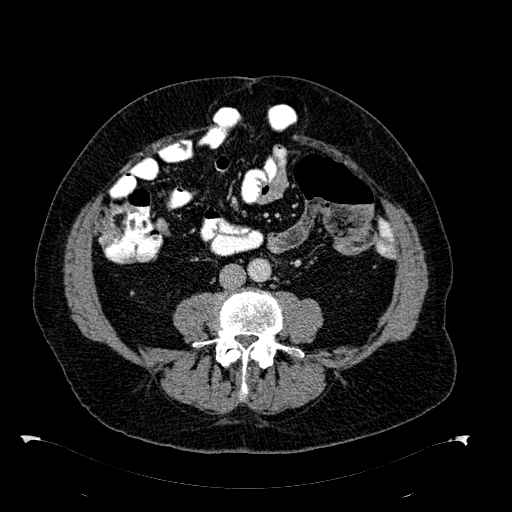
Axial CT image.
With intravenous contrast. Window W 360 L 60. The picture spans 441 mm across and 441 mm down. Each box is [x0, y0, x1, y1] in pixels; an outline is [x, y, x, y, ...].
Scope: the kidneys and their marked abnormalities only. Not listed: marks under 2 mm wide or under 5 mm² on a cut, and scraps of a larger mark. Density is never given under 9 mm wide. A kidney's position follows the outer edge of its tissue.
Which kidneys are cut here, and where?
No kidney is on this slice, which lies about 3 cm below the level of the kidneys.
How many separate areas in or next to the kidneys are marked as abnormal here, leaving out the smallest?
None.